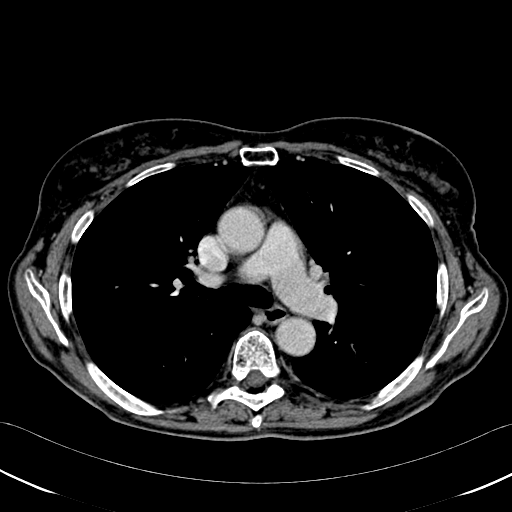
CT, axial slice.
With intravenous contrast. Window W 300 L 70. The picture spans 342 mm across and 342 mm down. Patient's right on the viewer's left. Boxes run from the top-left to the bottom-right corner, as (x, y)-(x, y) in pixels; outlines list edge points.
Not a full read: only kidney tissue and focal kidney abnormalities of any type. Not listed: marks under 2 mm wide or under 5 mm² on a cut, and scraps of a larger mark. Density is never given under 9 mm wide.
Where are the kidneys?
The slice lies above the level of the kidneys, by roughly 16 cm; no kidney tissue is cut.
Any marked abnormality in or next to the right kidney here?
No.
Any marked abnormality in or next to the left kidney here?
No.